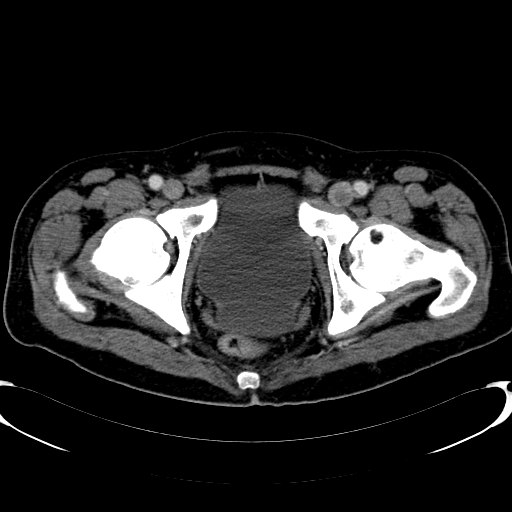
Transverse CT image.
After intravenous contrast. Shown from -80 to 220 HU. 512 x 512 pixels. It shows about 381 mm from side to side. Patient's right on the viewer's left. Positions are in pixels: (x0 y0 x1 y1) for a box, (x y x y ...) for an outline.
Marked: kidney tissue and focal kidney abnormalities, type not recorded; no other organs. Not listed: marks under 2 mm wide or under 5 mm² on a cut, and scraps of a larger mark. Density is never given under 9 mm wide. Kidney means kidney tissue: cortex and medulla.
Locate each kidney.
The slice lies below the level of the kidneys, by about 20 cm; no kidney tissue is cut.
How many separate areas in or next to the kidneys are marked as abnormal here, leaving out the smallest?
None.